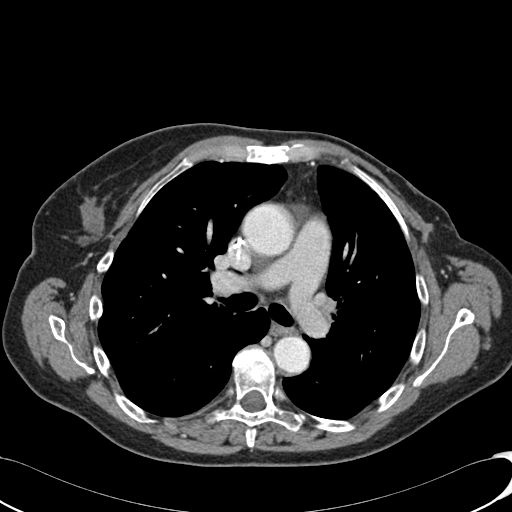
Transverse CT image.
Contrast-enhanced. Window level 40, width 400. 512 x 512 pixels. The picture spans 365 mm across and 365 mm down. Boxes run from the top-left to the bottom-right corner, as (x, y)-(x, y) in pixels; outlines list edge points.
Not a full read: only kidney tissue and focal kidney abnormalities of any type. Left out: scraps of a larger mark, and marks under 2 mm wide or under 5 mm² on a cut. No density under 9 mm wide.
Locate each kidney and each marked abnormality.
The slice lies above the level of the kidneys, by about 13 cm; no kidney tissue is cut.